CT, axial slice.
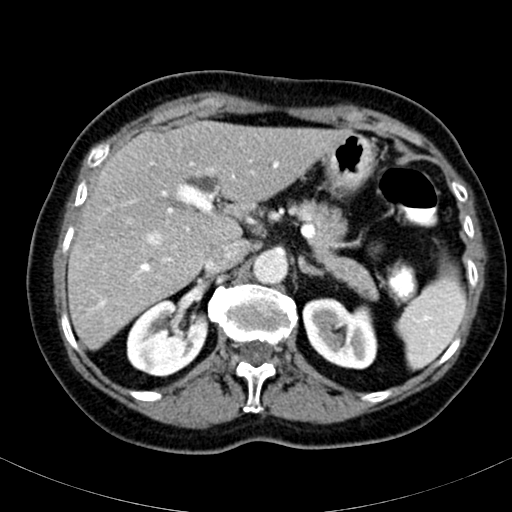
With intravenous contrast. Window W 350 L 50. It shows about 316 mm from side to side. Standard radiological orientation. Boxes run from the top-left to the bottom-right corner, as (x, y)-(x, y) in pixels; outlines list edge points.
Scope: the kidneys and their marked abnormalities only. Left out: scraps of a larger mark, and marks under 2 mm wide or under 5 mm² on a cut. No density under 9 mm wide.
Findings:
Right kidney (125, 299)-(209, 379); the slice crosses its middle third. The left renal parenchyma is at (301, 298)-(378, 371); the slice crosses its upper third.
Right renal focal lesion, at (145, 357)-(151, 368); only its edge is cut here.
The left kidney shows no marked focal lesion here.